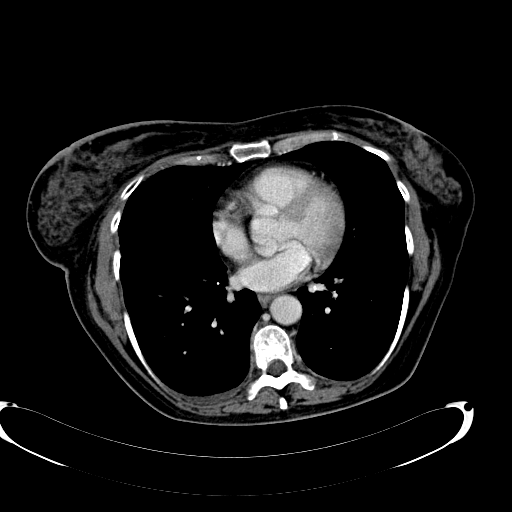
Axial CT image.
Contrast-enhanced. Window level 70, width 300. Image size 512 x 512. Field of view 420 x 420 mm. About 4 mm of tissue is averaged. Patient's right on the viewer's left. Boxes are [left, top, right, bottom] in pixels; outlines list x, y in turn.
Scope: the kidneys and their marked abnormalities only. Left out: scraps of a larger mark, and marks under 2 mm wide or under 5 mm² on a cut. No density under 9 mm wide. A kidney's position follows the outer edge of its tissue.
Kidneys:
The slice lies above the level of the kidneys, by roughly 10 cm; no kidney tissue is cut.